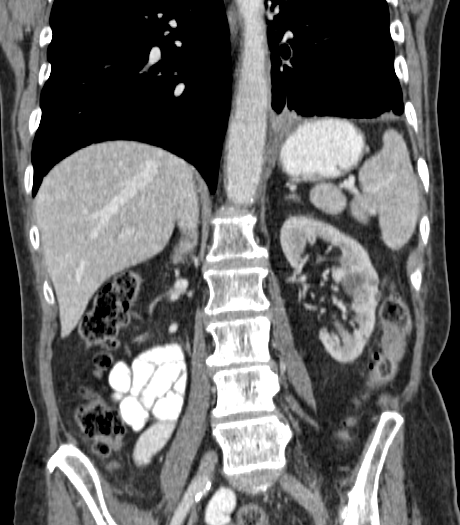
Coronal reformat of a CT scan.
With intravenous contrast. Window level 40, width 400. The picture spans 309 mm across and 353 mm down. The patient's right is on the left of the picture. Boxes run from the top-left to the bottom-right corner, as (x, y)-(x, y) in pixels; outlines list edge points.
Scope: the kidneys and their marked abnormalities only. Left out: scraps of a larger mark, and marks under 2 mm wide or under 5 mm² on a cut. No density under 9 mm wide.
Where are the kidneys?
The right kidney is not seen on this cut. Left kidney tissue: outline (292, 217) (306, 217) (308, 219) (315, 219) (320, 223) (327, 223) (348, 237) (352, 237) (364, 248) (371, 264) (379, 277) (378, 293) (375, 297) (378, 303) (376, 305) (376, 316) (374, 319) (373, 332) (369, 338) (366, 338) (364, 335) (363, 337) (363, 338) (368, 339) (368, 342) (365, 345) (364, 350) (358, 359) (354, 360) (351, 364) (340, 364) (333, 359) (325, 350) (325, 347) (321, 341) (319, 333) (323, 328) (326, 328) (330, 333) (336, 333) (339, 331) (340, 328) (344, 328) (350, 333) (353, 331) (355, 327) (355, 312) (352, 308) (352, 298) (349, 293) (354, 288) (360, 288) (365, 281) (358, 273) (356, 273) (354, 275) (348, 275) (345, 281) (340, 283) (334, 281) (333, 277) (340, 265) (340, 251) (338, 248) (335, 248) (325, 241) (322, 241) (321, 239) (317, 239) (316, 241) (306, 247) (304, 252) (304, 261) (300, 266) (297, 268) (290, 266) (285, 258) (282, 249) (280, 235) (284, 224) (287, 222) (288, 219).
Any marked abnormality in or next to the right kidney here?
No.
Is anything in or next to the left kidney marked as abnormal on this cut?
Yes. Focal abnormality of the left kidney, mid portion, 16 x 12 mm, at (340, 272)-(366, 293); about 30 HU inside, hypodense to the adjacent parenchyma (110 HU). The left kidney has a focal abnormality of 7 x 6 mm, lateral part, at (374, 290)-(384, 302).